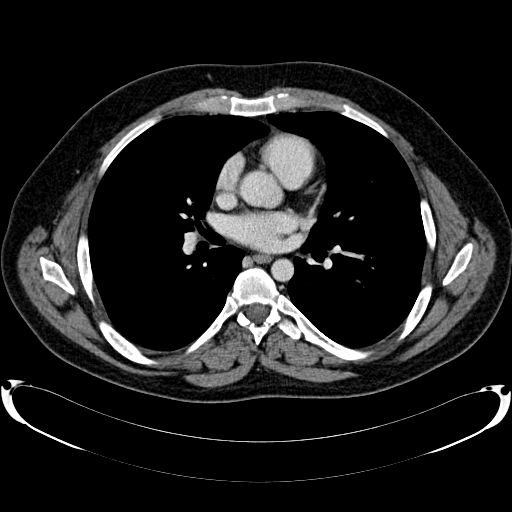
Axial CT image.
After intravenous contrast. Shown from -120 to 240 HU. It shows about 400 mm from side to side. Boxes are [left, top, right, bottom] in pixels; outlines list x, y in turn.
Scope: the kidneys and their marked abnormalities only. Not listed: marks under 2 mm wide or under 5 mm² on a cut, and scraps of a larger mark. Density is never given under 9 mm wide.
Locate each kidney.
No kidney is on this slice, which lies roughly 15 cm above the level of the kidneys.
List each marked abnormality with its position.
None.